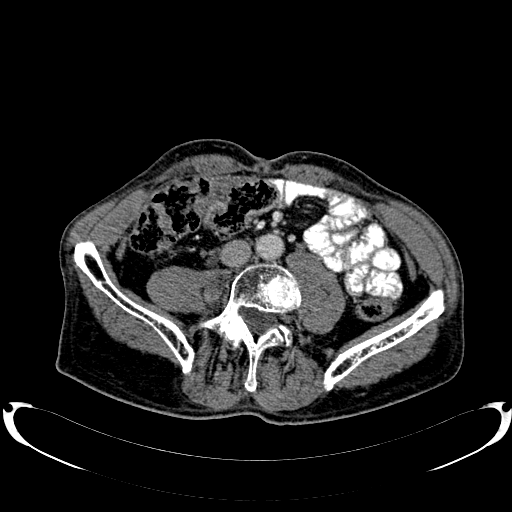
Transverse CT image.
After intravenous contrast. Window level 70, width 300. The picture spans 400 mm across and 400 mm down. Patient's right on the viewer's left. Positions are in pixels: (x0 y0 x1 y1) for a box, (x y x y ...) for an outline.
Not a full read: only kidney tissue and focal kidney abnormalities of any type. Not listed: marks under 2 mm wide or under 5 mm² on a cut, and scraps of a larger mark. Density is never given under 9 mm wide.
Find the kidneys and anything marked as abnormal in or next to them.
This slice is less than 3 cm below the level of the kidneys and shows no kidney.